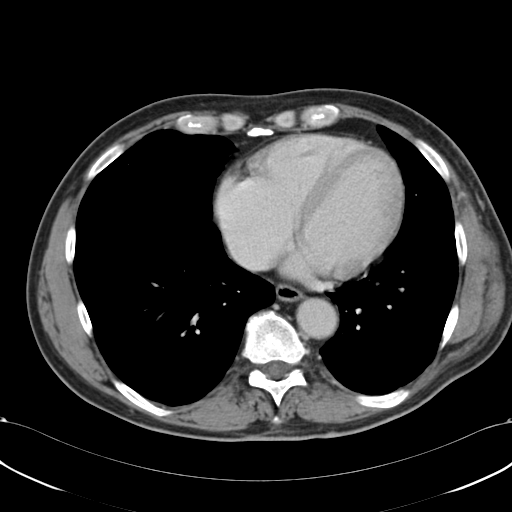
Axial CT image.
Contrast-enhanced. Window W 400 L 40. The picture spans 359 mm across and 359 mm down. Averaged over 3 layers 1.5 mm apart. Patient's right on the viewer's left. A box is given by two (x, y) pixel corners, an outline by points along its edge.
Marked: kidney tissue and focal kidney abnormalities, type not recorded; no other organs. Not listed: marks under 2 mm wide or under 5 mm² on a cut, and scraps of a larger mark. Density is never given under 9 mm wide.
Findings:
No kidney is on this slice, which lies roughly 10 cm above the level of the kidneys.